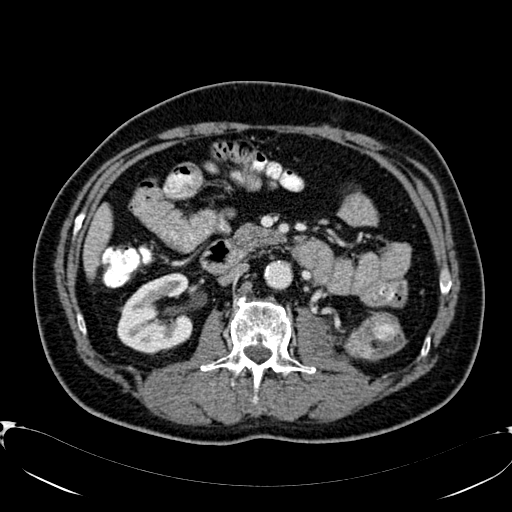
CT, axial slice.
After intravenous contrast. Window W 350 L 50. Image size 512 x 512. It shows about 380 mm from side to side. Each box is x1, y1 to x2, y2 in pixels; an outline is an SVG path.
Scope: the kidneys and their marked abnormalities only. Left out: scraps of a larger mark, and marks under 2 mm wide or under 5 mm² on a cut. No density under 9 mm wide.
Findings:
Right kidney tissue: x1=116 y1=271 x2=194 y2=354, cut through its interpolar region. There is no left kidney.
No focal abnormality is marked in the right kidney on this image.